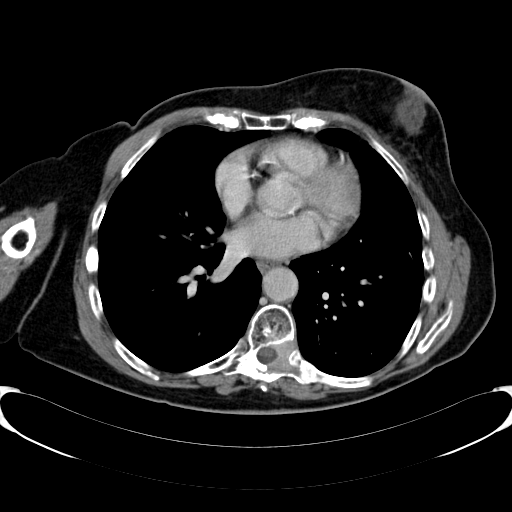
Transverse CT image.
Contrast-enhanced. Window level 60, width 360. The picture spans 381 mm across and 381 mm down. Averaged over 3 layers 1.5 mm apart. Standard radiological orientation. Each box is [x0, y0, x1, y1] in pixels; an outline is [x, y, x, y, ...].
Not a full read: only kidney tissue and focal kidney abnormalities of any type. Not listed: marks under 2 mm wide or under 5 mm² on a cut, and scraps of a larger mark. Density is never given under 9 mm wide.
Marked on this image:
This slice is about 7 cm above the level of the kidneys and shows no kidney.